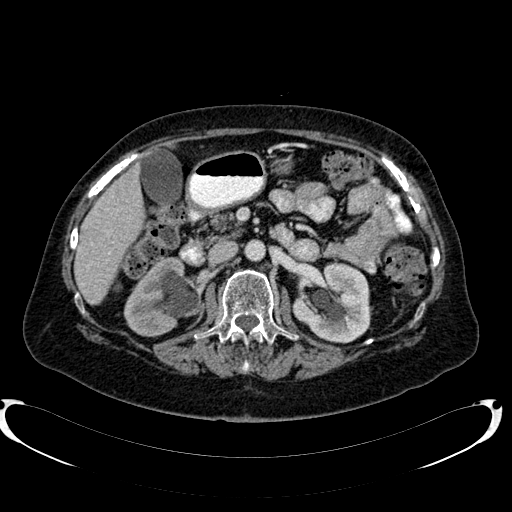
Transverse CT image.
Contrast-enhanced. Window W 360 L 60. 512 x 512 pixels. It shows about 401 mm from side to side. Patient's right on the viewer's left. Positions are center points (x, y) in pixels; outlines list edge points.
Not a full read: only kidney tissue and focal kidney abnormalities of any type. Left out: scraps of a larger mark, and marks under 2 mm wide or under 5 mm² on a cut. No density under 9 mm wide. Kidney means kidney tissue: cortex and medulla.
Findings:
Right kidney tissue: outline (166, 258) (176, 258) (184, 263) (184, 274) (182, 277) (178, 277) (174, 280) (169, 280) (163, 284) (162, 296) (156, 305) (156, 307) (162, 314) (168, 318) (173, 319) (176, 322) (176, 325) (163, 335) (143, 336) (138, 334) (129, 326) (125, 316) (126, 304) (134, 288) (144, 275) (158, 260); the slice crosses its middle third. Left kidney tissue: outline (329, 264) (345, 264) (346, 266) (358, 269) (360, 272) (363, 273) (366, 278) (366, 281) (368, 282) (370, 305) (369, 328) (366, 330) (364, 335) (351, 342) (333, 342) (318, 337) (310, 329) (308, 325) (297, 318) (294, 313) (295, 301) (297, 299) (301, 299) (315, 314) (318, 314) (321, 317) (335, 319) (343, 316) (343, 314) (345, 313) (345, 310) (343, 309) (341, 304) (341, 292) (331, 289) (331, 287) (328, 285) (326, 277) (324, 276) (324, 268), cut through its middle third.
No abnormality is recorded in either kidney on this cut.